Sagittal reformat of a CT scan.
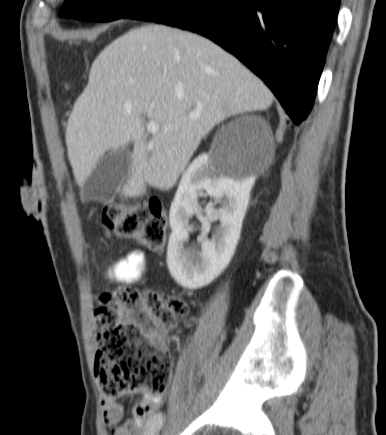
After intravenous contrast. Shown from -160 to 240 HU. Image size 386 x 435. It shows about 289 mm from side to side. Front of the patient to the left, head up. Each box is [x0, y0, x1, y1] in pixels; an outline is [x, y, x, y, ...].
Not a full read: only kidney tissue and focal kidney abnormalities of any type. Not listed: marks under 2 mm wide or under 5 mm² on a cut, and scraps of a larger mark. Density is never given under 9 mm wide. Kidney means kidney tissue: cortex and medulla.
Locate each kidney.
Right kidney tissue: outline [208, 152, 210, 155, 211, 167, 216, 174, 225, 175, 233, 178, 242, 178, 248, 176, 257, 177, 253, 183, 248, 209, 244, 217, 243, 224, 240, 230, 240, 236, 232, 260, 223, 272, 209, 285, 189, 292, 177, 284, 168, 268, 168, 242, 172, 231, 171, 226, 169, 224, 169, 212, 172, 202, 175, 198, 177, 189, 179, 187, 181, 177, 184, 172, 196, 157].
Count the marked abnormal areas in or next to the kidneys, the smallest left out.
One.
- 55 by 46 mm lesion of the right kidney, posterior upper pole, outline [245, 112, 261, 117, 268, 124, 269, 131, 271, 132, 274, 141, 271, 164, 261, 173, 250, 177, 231, 178, 223, 175, 214, 174, 210, 166, 209, 156, 209, 151, 214, 137, 222, 125, 228, 124, 234, 120, 240, 113]; about 35 HU inside, hypodense to the adjacent parenchyma (130 HU).